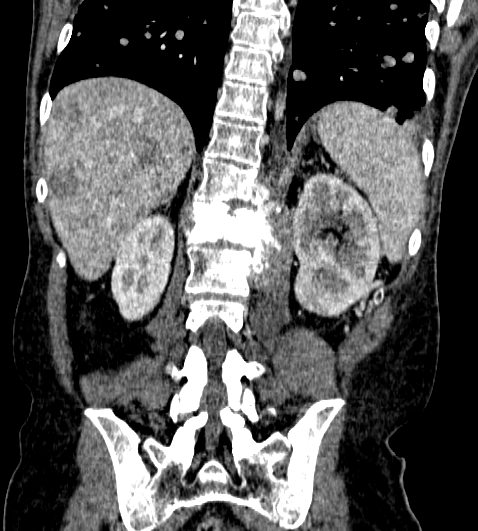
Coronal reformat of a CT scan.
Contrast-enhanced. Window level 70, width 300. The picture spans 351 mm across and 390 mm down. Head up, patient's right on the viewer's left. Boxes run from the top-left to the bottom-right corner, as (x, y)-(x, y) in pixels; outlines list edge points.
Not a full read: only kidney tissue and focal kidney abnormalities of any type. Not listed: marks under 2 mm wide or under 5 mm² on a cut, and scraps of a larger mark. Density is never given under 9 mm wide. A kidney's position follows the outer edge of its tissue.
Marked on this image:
Right kidney (110, 215)-(176, 323). Left kidney (292, 172)-(382, 317).
No focal abnormality is marked in either kidney on this image.